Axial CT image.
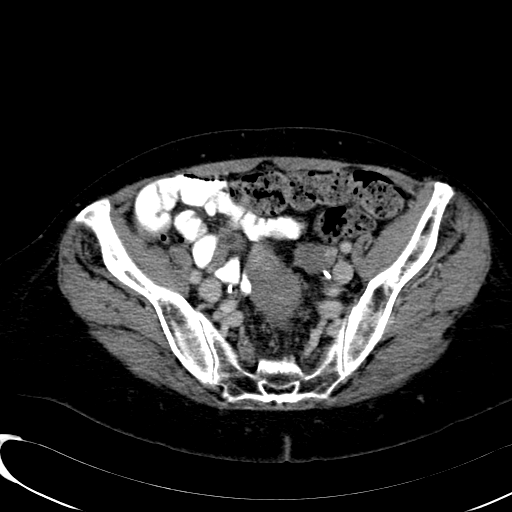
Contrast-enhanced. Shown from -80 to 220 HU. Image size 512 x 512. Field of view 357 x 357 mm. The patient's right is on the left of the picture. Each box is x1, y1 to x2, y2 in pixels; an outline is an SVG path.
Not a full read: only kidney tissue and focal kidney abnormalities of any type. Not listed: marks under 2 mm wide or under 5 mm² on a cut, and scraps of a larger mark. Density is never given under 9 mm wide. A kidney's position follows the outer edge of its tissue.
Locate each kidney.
The slice lies below the level of the kidneys, by about 10 cm; no kidney tissue is cut.
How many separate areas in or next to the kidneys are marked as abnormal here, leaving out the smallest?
None.